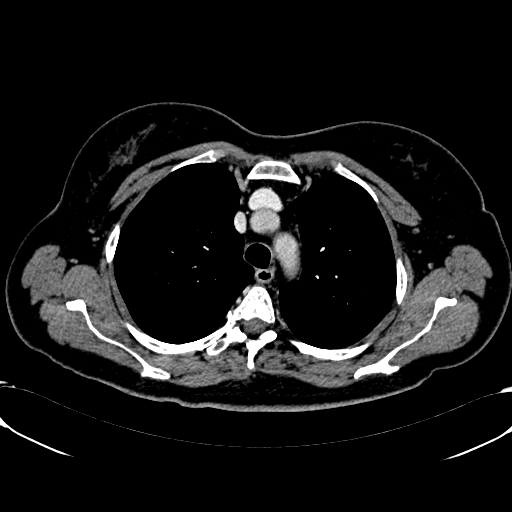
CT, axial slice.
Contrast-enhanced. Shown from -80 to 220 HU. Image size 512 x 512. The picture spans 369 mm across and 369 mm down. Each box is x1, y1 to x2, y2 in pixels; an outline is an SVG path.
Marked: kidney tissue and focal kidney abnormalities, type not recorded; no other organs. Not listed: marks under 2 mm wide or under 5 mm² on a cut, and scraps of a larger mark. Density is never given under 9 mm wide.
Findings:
No kidney is on this slice, which lies roughly 19 cm above the level of the kidneys.